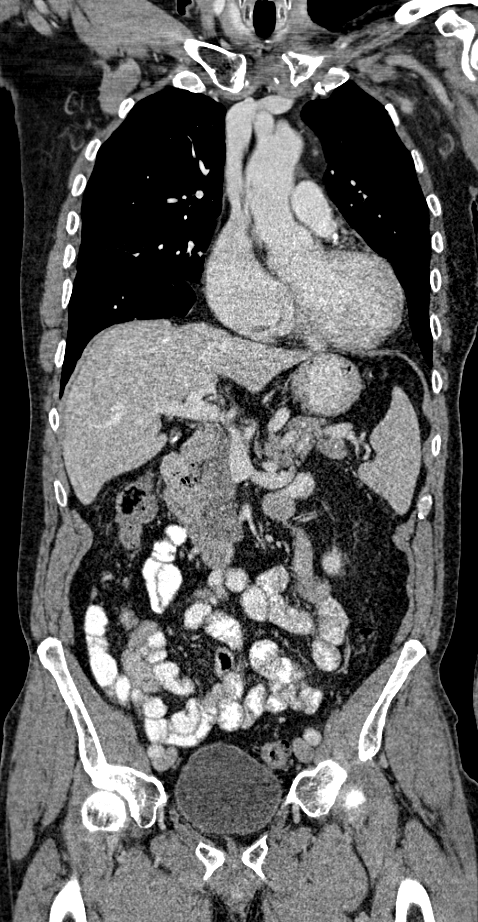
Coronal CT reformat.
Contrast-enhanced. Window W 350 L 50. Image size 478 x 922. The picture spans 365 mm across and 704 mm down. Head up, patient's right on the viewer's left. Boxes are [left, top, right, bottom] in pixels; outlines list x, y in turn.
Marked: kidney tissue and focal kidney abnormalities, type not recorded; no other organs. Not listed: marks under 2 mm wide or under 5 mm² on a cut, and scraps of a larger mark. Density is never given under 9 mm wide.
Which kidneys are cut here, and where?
The right kidney is not seen on this cut. The left renal parenchyma is at [321, 548, 344, 576].
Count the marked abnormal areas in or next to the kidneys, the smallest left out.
None.
No focal abnormality is marked in the left kidney on this image.